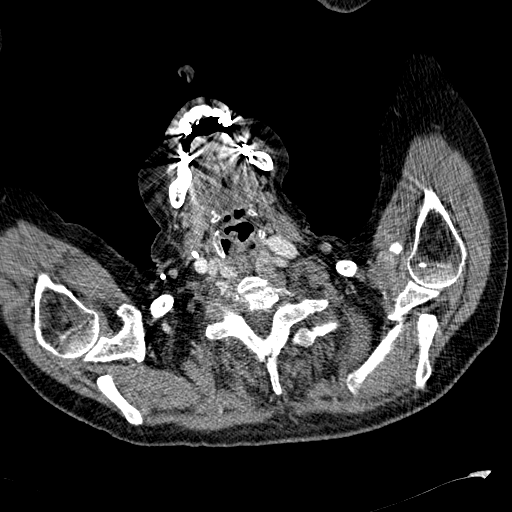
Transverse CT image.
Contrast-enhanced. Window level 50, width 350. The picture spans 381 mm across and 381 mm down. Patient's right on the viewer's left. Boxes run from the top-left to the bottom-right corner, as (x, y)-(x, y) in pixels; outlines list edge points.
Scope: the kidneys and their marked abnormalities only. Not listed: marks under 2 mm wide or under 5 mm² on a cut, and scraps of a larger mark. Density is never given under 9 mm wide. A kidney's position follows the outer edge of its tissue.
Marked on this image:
No kidney is on this slice, which lies about 22 cm above the level of the kidneys.